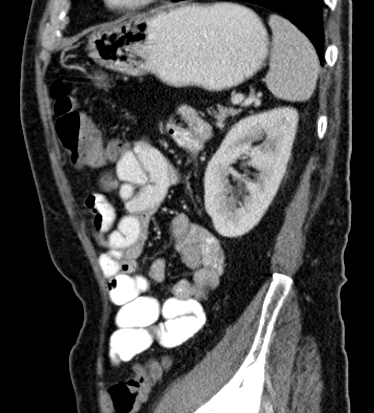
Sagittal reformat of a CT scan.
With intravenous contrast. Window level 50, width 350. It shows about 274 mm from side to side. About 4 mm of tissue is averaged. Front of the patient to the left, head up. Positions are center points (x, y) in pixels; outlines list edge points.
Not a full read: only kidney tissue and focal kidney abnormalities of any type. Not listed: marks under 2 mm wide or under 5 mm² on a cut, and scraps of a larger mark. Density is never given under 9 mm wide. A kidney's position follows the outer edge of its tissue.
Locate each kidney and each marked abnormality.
Left kidney tissue: outline (281, 107) (290, 107) (295, 109) (299, 116) (294, 141) (290, 151) (290, 160) (286, 167) (285, 174) (273, 196) (272, 201) (264, 215) (256, 225) (242, 236) (222, 236) (215, 230) (205, 208) (204, 176) (206, 172) (206, 167) (210, 160) (218, 151) (223, 139) (230, 130) (239, 122) (249, 116).
No focal abnormality is marked in the left kidney on this image.